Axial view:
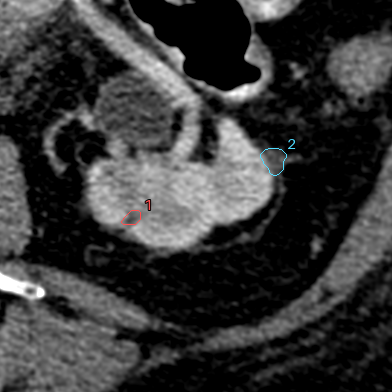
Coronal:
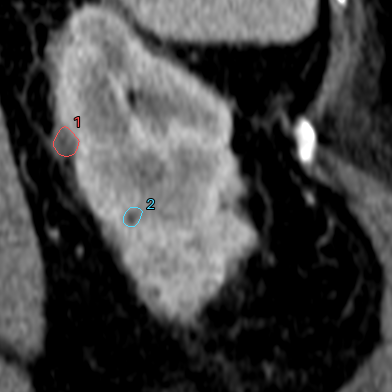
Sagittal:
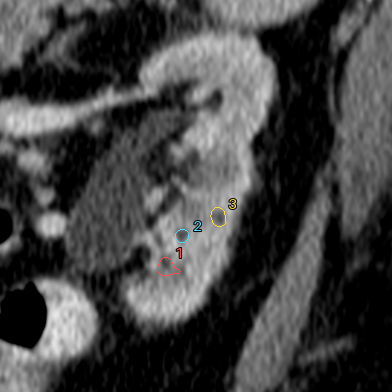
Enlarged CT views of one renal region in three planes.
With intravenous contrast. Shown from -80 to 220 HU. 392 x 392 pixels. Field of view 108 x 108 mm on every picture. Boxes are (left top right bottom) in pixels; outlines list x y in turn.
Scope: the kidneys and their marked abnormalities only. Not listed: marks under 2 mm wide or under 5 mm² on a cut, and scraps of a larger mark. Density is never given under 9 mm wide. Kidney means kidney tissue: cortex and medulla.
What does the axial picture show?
Left kidney tissue: (80 114 277 256), at the level of its mid portion.
1. 5 by 3 mm lesion of the left kidney, posteromedial part.
2. Lesion of the left kidney, lateral part, 7 by 6 mm.
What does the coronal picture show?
The left renal parenchyma is at (48 0 259 323).
1. Lesion of the left kidney, medial part, 7 by 6 mm.
2. 5 by 4 mm lesion of the left kidney, medial part.
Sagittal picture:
Left kidney tissue: (121 22 277 329).
1. 6 by 4 mm lesion of the left kidney.
2. Left renal lesion, under 5 mm on this cut.
3. Lesion of the left kidney, smaller than 5 mm in this plane.
The lesion at (121 210 141 225) (axial), (123 207 143 227) (coronal) and (210 207 227 227) (sagittal) is one and the same: left kidney, posteromedial mid portion, 4 mm wide, 4 mm deep and 4 mm tall on these cuts.